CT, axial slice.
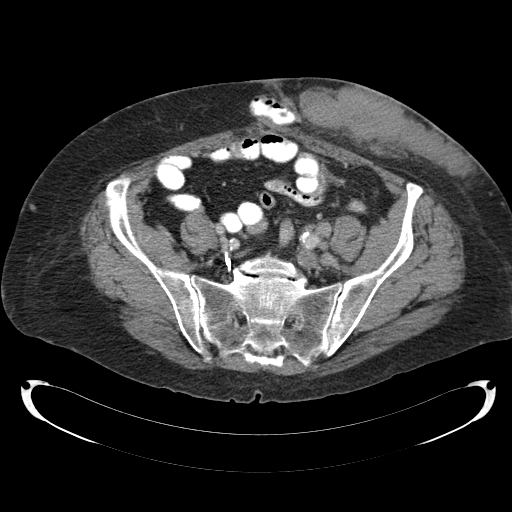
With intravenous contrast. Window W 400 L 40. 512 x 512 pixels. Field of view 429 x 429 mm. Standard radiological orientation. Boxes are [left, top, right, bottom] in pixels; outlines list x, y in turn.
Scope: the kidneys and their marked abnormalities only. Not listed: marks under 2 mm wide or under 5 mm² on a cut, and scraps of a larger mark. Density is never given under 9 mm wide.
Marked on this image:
No kidney is on this slice, which lies about 9 cm below the level of the kidney.